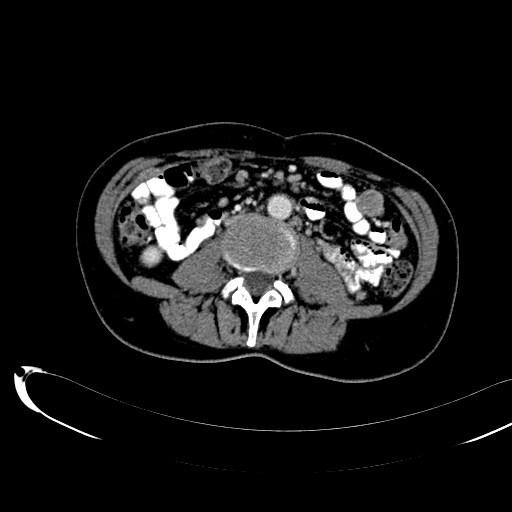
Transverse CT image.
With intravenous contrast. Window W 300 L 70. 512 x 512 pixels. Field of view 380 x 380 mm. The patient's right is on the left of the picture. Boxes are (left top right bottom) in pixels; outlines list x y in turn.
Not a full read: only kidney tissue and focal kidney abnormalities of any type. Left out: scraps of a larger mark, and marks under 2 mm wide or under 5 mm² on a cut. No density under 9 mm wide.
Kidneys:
Right kidney tissue: (139 245 164 267); the slice crosses its lower pole. The left kidney is not seen on this cut.
No abnormality is recorded in the right kidney on this cut.